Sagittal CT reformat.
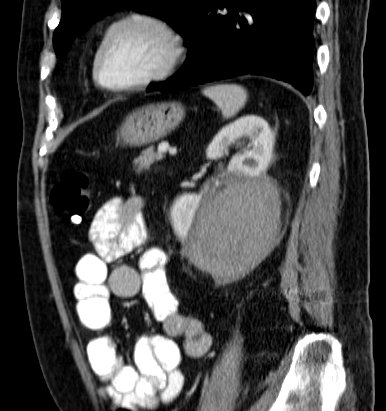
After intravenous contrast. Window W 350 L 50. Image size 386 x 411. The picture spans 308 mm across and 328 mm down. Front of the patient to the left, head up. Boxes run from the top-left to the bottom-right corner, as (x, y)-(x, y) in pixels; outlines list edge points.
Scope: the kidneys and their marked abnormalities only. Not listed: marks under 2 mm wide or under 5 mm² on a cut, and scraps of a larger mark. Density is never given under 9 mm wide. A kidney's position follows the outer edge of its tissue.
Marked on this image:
Left kidney tissue: in two parts, outline (200, 191) (204, 192) (200, 197) (201, 199) (198, 204) (198, 207) (196, 209) (196, 212) (193, 214) (194, 217) (192, 219) (191, 225) (188, 228) (189, 229) (187, 235) (183, 240) (183, 242) (180, 243) (174, 231) (171, 219) (172, 205) (180, 196) (188, 194) (195, 195) and outline (247, 115) (257, 115) (263, 117) (268, 122) (269, 126) (274, 133) (273, 157) (275, 163) (271, 165) (269, 169) (262, 175) (253, 175) (250, 173) (238, 173) (233, 170) (227, 169) (229, 162) (235, 156) (243, 152) (243, 148) (246, 146) (250, 146) (252, 145) (249, 141) (246, 145) (232, 146) (226, 154) (219, 158) (207, 157) (207, 147) (218, 132) (234, 120) (237, 120) (240, 117).
| Finding | Site and notes | Size | Density | Location |
|---|---|---|---|---|
| focal lesion, left kidney | - | 9.8 x 7.4 cm | about 60 HU inside, darker than the nearby kidney tissue (about 125 HU) | outline (226, 169) (231, 169) (239, 173) (251, 173) (254, 175) (261, 175) (263, 173) (268, 173) (277, 181) (278, 193) (281, 203) (279, 220) (280, 228) (282, 230) (282, 238) (276, 246) (247, 274) (233, 282) (217, 285) (212, 276) (203, 270) (196, 268) (185, 258) (182, 253) (181, 244) (191, 224) (192, 218) (194, 216) (193, 213) (196, 211) (196, 208) (201, 199) (200, 196) (205, 193) (201, 191) (205, 186) (205, 184) (210, 181) (210, 178) (215, 175) (218, 175) |
| focal lesion, left kidney | - | 1.1 x 0.7 cm | - | (242, 157)-(258, 168) |